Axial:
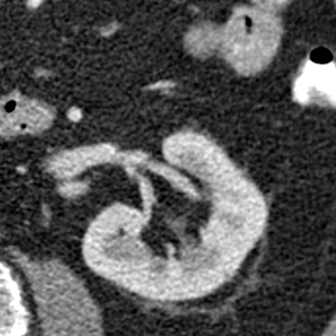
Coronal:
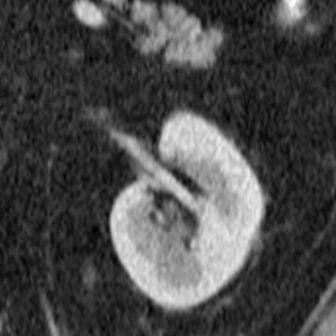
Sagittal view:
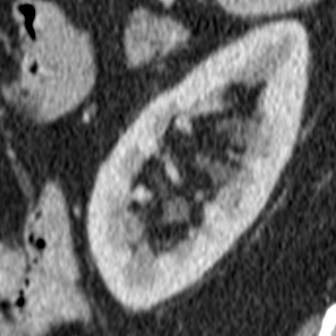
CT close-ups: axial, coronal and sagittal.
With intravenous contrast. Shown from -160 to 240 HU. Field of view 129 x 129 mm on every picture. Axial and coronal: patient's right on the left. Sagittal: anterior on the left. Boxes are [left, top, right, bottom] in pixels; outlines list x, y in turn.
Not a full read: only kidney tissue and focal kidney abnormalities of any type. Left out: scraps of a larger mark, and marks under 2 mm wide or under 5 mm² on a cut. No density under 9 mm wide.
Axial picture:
The left renal parenchyma is at [80, 128, 270, 304].
The left kidney shows no marked lesion here.
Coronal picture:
Left kidney [108, 109, 267, 315].
No lesion is recorded in the left kidney on this cut.
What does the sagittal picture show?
Left kidney tissue: [84, 16, 311, 317].
The left kidney shows no marked lesion here.